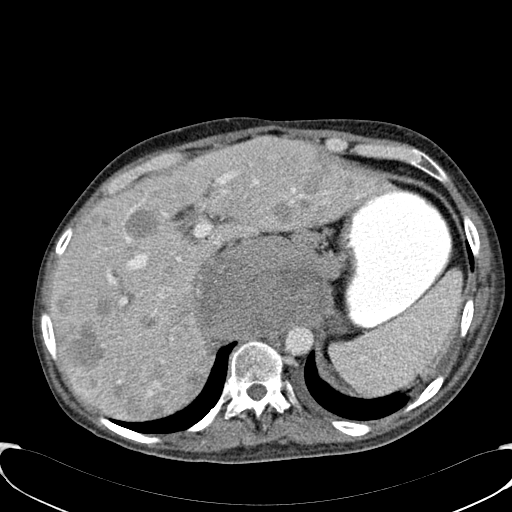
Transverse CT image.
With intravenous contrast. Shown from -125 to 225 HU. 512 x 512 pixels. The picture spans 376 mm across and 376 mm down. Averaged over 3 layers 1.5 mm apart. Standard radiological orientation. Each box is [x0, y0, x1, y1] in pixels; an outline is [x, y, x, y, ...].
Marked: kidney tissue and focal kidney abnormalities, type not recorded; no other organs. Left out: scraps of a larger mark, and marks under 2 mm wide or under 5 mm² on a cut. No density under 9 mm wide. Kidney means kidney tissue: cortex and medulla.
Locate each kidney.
No kidney is on this slice, which lies about 3 cm above the level of the kidneys.
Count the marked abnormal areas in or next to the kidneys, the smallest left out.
None.